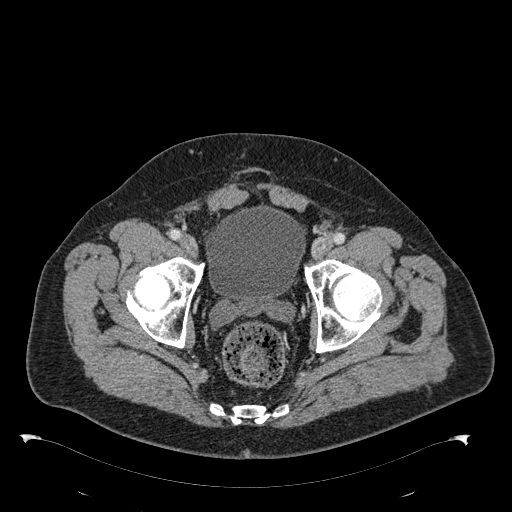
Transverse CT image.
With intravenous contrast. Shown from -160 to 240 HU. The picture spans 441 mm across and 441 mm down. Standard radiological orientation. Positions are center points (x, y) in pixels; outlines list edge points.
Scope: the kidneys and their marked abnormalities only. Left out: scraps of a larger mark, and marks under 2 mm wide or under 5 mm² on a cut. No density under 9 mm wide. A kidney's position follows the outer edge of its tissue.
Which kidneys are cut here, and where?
The slice lies below the level of the kidneys, by about 17 cm; no kidney tissue is cut.
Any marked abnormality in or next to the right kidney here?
No.
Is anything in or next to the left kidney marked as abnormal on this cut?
No.